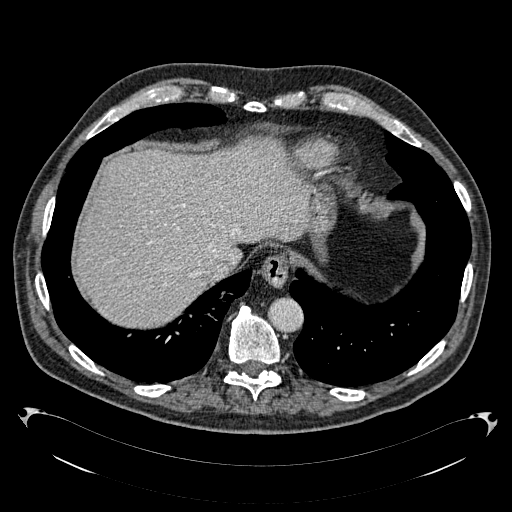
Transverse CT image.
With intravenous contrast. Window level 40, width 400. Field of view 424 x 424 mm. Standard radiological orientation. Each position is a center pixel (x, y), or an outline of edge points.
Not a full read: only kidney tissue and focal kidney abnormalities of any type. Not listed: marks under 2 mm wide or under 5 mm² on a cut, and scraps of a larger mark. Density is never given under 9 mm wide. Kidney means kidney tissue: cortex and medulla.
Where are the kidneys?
This slice is about 6 cm above the level of the kidney and shows no kidney.
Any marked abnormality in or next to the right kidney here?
No.
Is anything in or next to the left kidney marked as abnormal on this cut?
No.